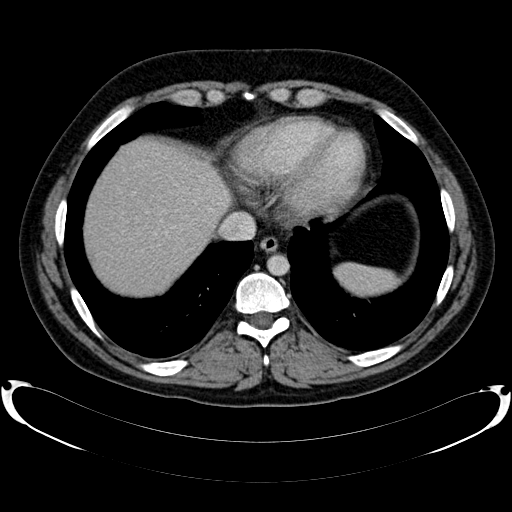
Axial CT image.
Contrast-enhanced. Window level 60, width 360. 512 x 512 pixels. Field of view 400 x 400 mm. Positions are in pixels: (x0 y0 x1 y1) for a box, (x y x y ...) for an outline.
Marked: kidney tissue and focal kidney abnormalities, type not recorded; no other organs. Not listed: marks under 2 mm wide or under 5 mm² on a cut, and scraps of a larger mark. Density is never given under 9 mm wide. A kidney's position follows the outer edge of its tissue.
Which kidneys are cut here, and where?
No kidney is on this slice, which lies roughly 8 cm above the level of the kidneys.
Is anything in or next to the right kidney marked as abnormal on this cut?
No.
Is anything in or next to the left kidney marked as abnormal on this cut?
No.